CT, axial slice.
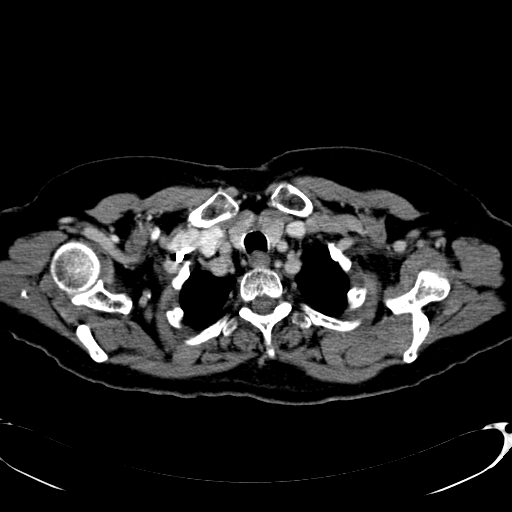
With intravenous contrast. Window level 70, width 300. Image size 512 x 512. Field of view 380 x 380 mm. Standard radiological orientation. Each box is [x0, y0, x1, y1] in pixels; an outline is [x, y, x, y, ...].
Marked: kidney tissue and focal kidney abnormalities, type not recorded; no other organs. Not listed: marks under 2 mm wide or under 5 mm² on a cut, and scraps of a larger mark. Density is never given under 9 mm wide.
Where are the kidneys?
No kidney is on this slice, which lies roughly 25 cm above the level of the kidneys.
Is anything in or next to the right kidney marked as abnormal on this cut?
No.
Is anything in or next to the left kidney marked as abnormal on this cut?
No.